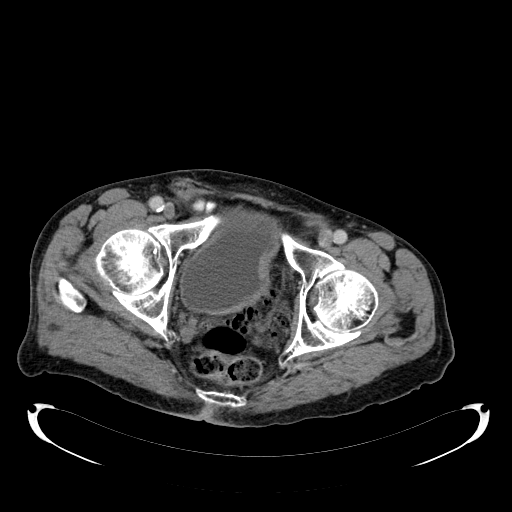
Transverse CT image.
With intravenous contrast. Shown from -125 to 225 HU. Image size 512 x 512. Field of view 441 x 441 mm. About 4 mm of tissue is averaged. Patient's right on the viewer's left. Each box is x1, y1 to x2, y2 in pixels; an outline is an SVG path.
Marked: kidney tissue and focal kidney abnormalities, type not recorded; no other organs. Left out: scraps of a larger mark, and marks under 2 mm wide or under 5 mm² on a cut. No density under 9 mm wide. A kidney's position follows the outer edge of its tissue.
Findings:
This slice is roughly 13 cm below the level of the kidneys and shows no kidney.